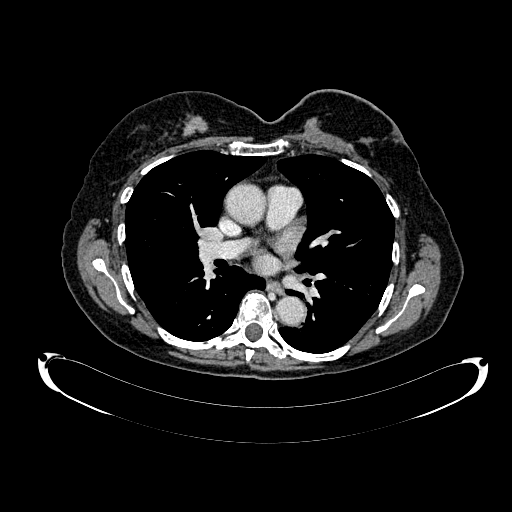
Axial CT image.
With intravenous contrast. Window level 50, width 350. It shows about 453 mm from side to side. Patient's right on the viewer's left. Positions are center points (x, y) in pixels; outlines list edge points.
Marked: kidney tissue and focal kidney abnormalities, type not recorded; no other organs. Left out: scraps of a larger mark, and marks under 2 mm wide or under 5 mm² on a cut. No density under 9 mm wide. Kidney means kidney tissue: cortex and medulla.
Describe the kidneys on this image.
The slice lies above the level of the kidneys, by roughly 15 cm; no kidney tissue is cut.